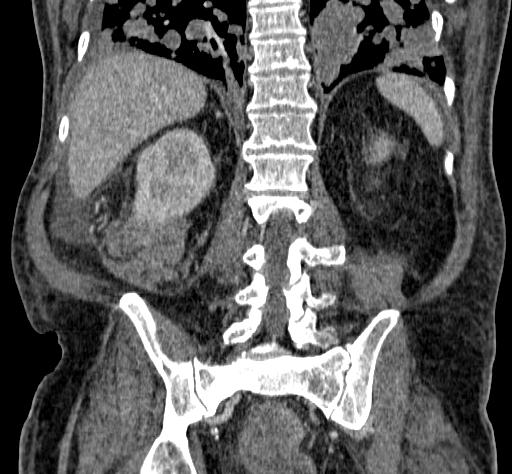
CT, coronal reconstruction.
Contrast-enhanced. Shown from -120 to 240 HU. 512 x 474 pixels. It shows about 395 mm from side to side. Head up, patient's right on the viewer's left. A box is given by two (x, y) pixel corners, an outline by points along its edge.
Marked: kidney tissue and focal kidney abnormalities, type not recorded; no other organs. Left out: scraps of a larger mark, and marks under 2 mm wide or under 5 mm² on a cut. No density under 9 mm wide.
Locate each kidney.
Right kidney tissue: outline (173, 128) (190, 128) (202, 138) (206, 146) (207, 152) (210, 155) (210, 160) (214, 165) (214, 183) (210, 191) (202, 198) (202, 200) (196, 206) (196, 208) (186, 215) (188, 220) (175, 220) (173, 222) (164, 222) (160, 224) (158, 222) (145, 222) (142, 218) (131, 218) (133, 215) (131, 212) (135, 209) (134, 205) (137, 185) (139, 182) (137, 179) (137, 160) (139, 158) (139, 155) (143, 152) (146, 146) (154, 142) (168, 130) (171, 130). Left kidney tissue: outline (381, 138) (384, 139) (388, 138) (390, 140) (391, 142) (391, 152) (389, 156) (384, 159) (373, 159) (372, 156) (375, 152) (375, 144).
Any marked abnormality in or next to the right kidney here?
Yes. The right kidney has a focal abnormality of 78 x 64 mm, outline (127, 218) (144, 218) (146, 222) (159, 222) (161, 224) (163, 222) (171, 222) (173, 220) (188, 220) (190, 222) (194, 222) (190, 227) (189, 231) (185, 233) (185, 239) (183, 240) (185, 246) (184, 252) (179, 257) (182, 260) (175, 261) (192, 263) (188, 269) (188, 276) (181, 276) (177, 280) (172, 280) (170, 282) (166, 282) (165, 284) (156, 285) (158, 286) (169, 286) (164, 290) (146, 290) (130, 282) (120, 282) (120, 278) (108, 274) (106, 267) (100, 262) (101, 259) (127, 258) (105, 257) (106, 254) (104, 251) (102, 251) (104, 248) (101, 246) (102, 244) (100, 241) (102, 236) (101, 234) (103, 232) (100, 229) (98, 228) (111, 227) (112, 226) (110, 222) (114, 220) (125, 220); mean about 40 HU, darker than the nearby kidney tissue (about 95 HU).
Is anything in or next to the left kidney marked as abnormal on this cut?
No. The left kidney shows no marked focal abnormality here.